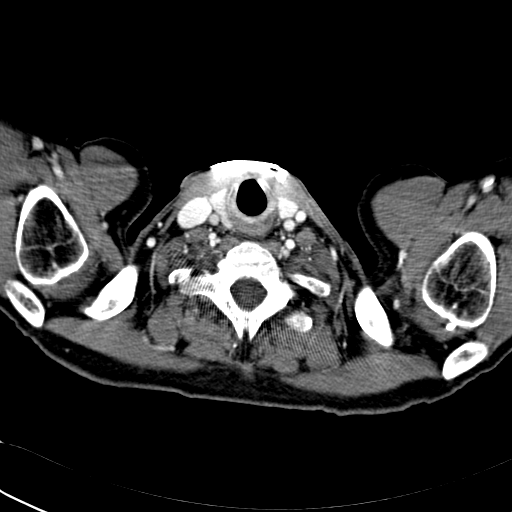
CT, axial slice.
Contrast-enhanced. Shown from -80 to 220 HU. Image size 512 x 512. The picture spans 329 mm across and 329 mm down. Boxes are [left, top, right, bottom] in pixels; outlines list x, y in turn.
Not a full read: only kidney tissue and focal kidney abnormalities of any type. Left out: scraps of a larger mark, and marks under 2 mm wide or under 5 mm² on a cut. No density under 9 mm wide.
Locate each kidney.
No kidney is on this slice, which lies roughly 29 cm above the level of the kidney.
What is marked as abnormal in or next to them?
None.